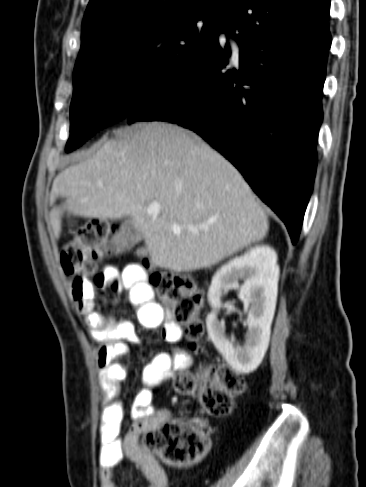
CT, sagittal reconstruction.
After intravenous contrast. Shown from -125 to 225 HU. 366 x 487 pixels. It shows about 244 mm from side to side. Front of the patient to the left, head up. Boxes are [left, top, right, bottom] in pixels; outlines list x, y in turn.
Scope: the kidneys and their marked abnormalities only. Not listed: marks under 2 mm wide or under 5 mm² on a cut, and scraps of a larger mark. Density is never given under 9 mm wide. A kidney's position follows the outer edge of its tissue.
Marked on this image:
Right kidney tissue: [205, 244, 282, 376].
No focal lesion is recorded in the right kidney on this cut.